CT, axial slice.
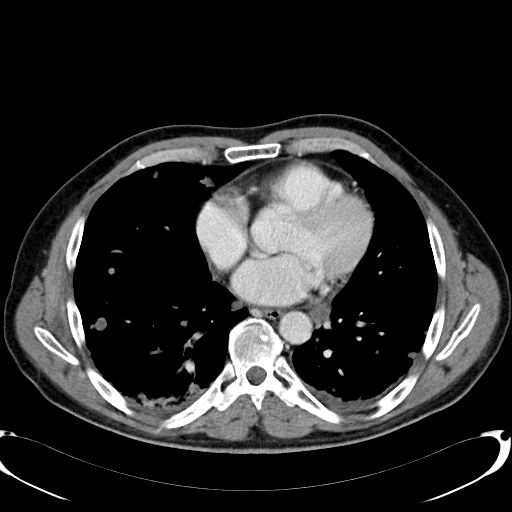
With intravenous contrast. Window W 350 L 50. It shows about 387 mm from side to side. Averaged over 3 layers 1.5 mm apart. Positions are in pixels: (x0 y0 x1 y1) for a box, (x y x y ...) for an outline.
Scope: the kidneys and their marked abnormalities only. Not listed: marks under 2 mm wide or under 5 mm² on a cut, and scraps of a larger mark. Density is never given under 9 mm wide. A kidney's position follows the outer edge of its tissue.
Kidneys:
This slice is roughly 9 cm above the level of the kidney and shows no kidney.